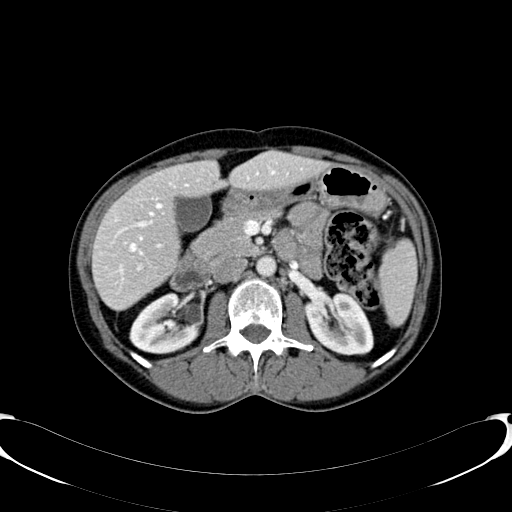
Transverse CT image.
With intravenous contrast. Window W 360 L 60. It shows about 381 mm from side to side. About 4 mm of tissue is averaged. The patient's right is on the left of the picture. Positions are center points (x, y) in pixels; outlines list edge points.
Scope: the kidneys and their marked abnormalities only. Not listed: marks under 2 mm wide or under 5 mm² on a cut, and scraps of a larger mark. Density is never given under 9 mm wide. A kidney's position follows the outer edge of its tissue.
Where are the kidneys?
Right kidney tissue: outline (169, 294) (176, 294) (180, 299) (176, 308) (162, 320) (162, 322) (167, 325) (167, 329) (169, 331) (175, 331) (184, 327) (195, 327) (197, 329) (195, 337) (190, 343) (182, 348) (166, 353) (151, 353) (136, 347) (130, 339) (131, 326) (134, 324) (138, 316) (149, 305) (164, 297) (164, 295), cut through its interpolar region. Left kidney tissue: outline (336, 294) (347, 294) (348, 296) (353, 298) (366, 314) (368, 322) (370, 323) (372, 336) (374, 337) (374, 345) (372, 346) (370, 352) (364, 353) (363, 355) (344, 355) (343, 353) (337, 353) (325, 347) (313, 335) (312, 330) (310, 329) (308, 319) (306, 318) (305, 305) (308, 302) (313, 302) (314, 304) (320, 306) (323, 312) (323, 318) (325, 321) (328, 321) (329, 326) (333, 329) (339, 329) (342, 326) (341, 320) (336, 311) (333, 309) (333, 297), cut through its interpolar region.
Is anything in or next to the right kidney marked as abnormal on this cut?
No. The right kidney shows no marked focal lesion here.
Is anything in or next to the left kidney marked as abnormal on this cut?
No. No focal abnormality is marked in the left kidney on this image.